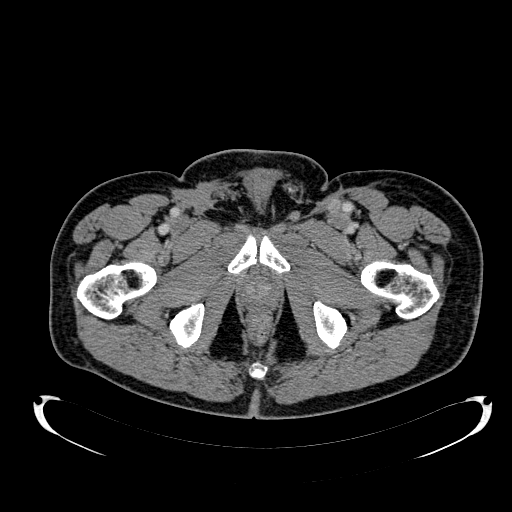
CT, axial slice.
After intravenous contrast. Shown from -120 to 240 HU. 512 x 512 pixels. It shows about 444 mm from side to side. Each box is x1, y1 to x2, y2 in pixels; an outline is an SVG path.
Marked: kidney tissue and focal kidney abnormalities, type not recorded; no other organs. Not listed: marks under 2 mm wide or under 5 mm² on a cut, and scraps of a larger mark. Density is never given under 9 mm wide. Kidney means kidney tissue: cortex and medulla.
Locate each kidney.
The slice lies below the level of the kidneys, by about 20 cm; no kidney tissue is cut.
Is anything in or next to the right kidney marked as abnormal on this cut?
No.
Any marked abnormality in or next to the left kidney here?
No.